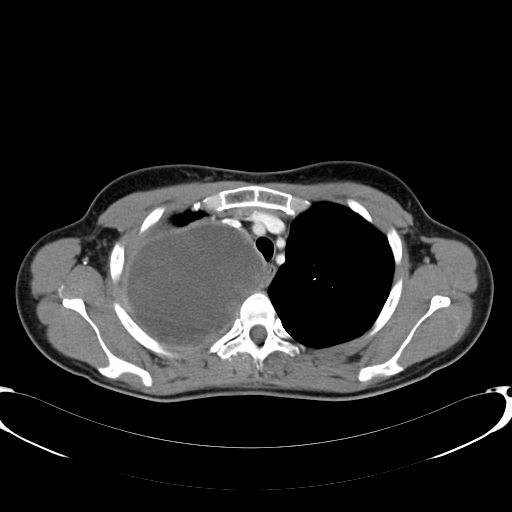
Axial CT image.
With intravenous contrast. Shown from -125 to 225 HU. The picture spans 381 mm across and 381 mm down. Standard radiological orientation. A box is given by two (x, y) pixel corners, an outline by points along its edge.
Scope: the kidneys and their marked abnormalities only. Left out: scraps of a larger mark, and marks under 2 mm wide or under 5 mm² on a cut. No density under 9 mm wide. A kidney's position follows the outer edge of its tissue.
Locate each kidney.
No kidney is on this slice, which lies about 20 cm above the level of the kidneys.
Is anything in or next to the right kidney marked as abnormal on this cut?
No.
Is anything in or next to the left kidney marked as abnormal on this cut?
No.